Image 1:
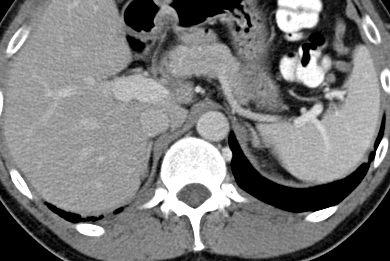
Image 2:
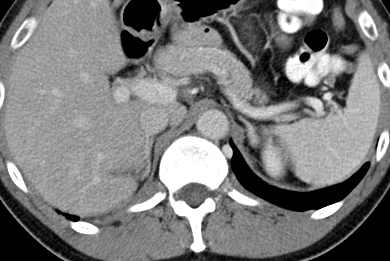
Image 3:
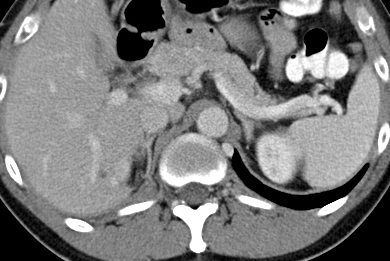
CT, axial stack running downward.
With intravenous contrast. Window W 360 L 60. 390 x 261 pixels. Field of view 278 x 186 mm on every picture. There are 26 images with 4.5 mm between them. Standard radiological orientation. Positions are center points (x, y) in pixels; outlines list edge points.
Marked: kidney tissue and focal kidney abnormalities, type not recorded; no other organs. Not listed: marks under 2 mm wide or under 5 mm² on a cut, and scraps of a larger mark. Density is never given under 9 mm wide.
The left kidney comes into view on image 2. The right kidney comes into view on image 3. No focal lesion is marked on images 1 to 3.
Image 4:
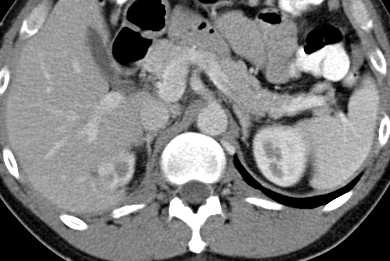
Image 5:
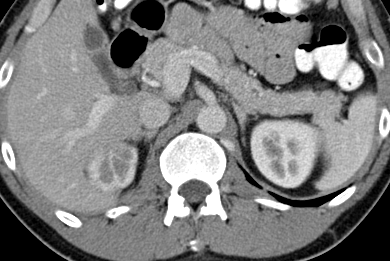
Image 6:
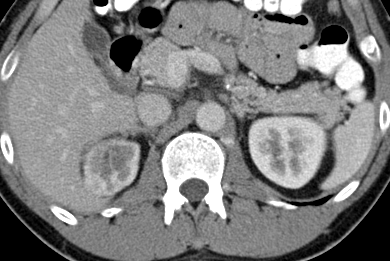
On image 4, right kidney center (116, 169) and left kidney center (280, 156). Images 4 to 6: no focal lesion recorded.
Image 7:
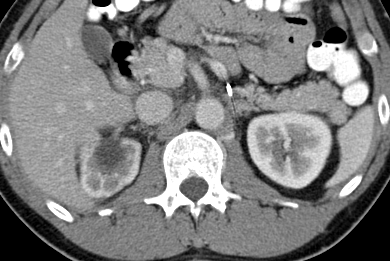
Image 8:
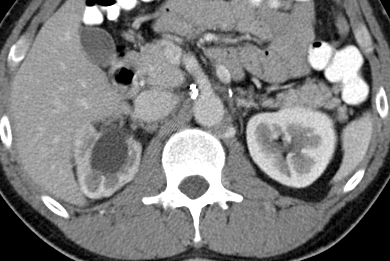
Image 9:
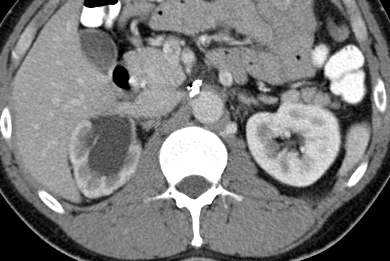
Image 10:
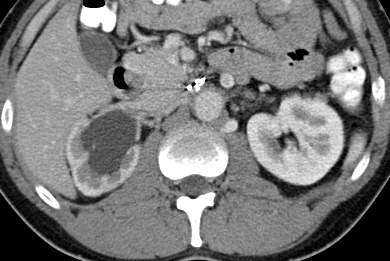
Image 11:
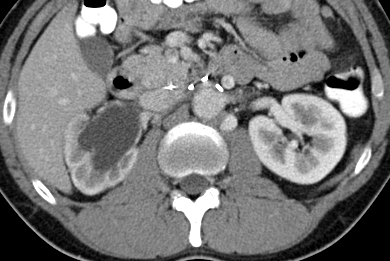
Image 11: right kidney center (101, 153) and left kidney center (297, 139). No focal lesion is marked on images 7 to 11.
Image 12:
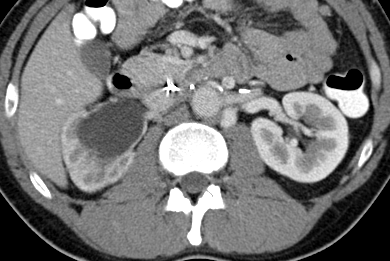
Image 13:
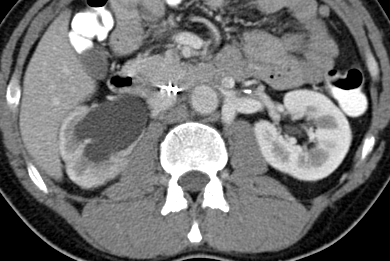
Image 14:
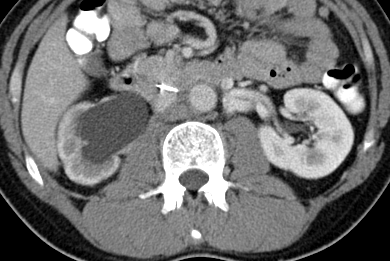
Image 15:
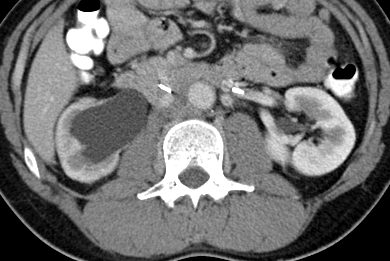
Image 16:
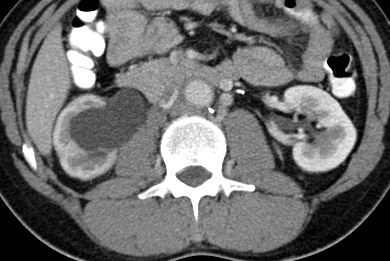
Image 12: right kidney center (97, 151) and left kidney center (300, 137). Images 12 to 16: no focal lesion recorded.
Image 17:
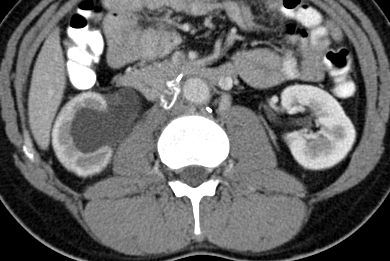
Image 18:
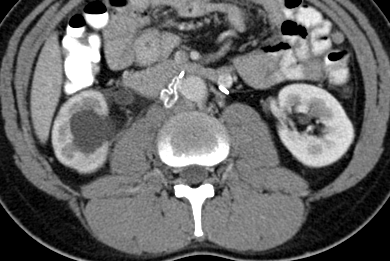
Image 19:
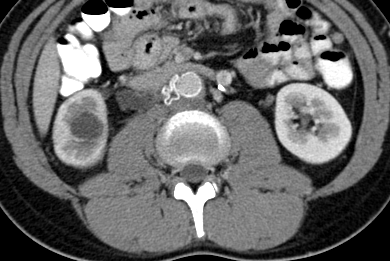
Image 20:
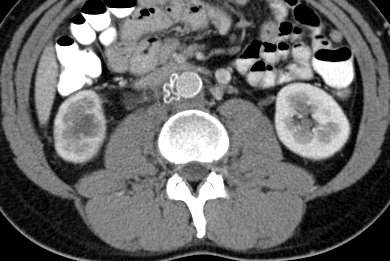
On image 20, right kidney center (79, 126) and left kidney center (312, 120). Images 17 to 20: no focal lesion recorded.
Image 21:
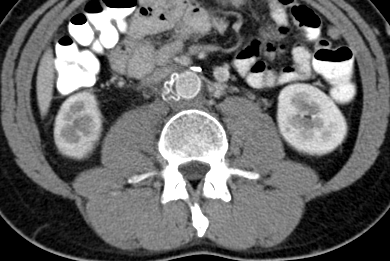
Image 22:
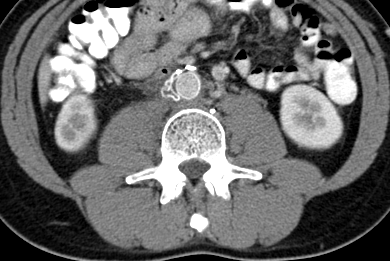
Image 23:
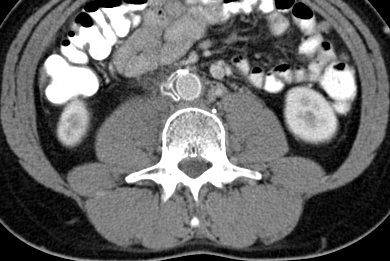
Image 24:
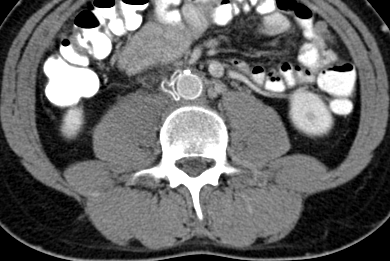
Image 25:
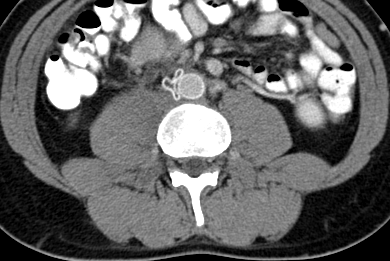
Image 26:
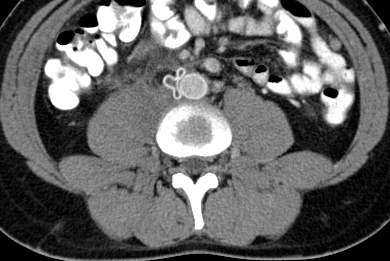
No focal lesion is marked on images 21 to 26. The right kidney ends on image 24. The left kidney ends on image 25.
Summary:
The right kidney measures about 11.5 cm from pole to pole (tissue volume about 110 mL), with no marked focal lesions.
The left kidney measures about 12 cm from pole to pole (tissue volume about 210 mL), with no marked focal lesions.